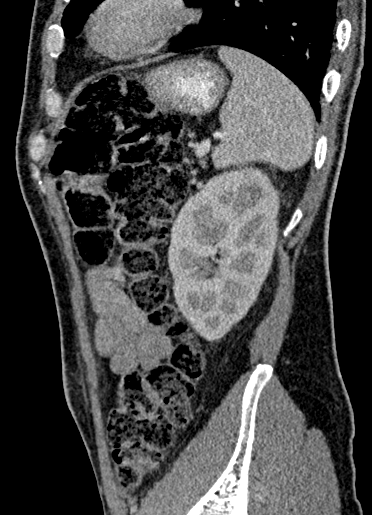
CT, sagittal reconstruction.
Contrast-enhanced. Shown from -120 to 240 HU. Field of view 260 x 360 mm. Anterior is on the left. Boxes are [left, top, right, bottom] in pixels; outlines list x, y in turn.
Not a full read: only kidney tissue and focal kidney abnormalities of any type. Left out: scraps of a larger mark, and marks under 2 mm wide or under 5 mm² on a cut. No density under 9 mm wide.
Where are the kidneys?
Left kidney [166, 168, 281, 342].
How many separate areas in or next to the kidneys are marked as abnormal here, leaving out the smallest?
None.
The left kidney shows no marked lesion here.